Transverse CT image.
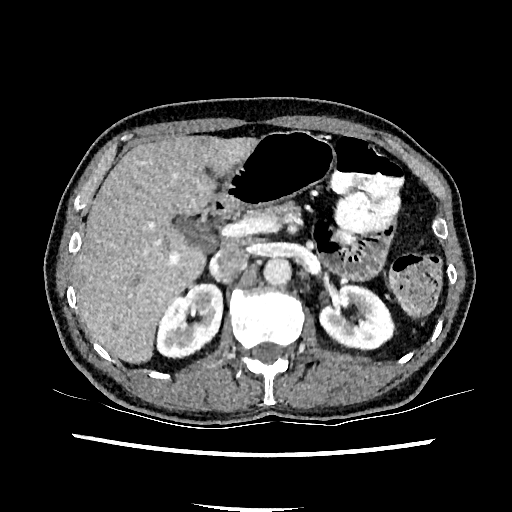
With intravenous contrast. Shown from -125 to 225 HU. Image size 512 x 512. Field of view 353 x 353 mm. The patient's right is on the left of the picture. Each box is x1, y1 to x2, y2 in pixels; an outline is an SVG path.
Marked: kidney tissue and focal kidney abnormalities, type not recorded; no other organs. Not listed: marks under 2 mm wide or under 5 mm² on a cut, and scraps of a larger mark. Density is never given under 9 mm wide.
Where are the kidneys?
Right kidney tissue: outline M200 284H212L221 292V295L223 297V314L220 327L216 334L199 350L193 352L188 356L165 357L158 350V331L160 330V321L162 315L164 314L165 309L171 304L173 300H175L177 297L185 296L189 293L191 289H193L196 286H199Z. Left kidney tissue: outline M347 285L361 286L365 289L370 290L372 293L376 294L380 298L384 305L387 307V309L389 310L390 318L393 322V335L387 341H385L380 347L371 350H361L360 348L347 347L346 345L336 341L334 337L329 335L323 328L320 320L321 310L323 307H333L330 309L344 315L349 321H351L355 325L357 324L358 316L360 315V311L357 309V307L352 303H345L343 300L340 304L339 289Z.
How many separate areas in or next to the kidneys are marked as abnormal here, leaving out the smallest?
None.
No focal abnormality is marked in either kidney on this image.